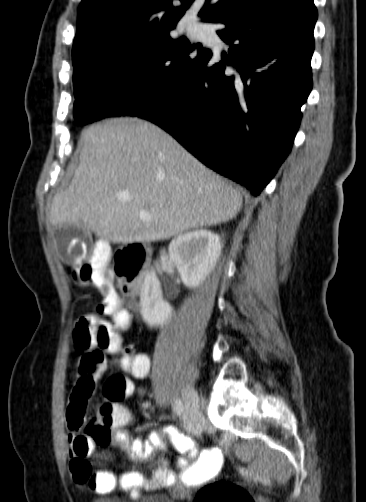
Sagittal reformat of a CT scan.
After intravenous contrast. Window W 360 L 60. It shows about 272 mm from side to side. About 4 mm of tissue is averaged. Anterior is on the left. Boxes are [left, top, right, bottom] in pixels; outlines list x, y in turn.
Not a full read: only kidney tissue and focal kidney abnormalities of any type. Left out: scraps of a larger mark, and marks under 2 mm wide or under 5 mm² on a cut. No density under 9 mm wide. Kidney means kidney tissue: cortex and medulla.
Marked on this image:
Right kidney tissue: in two parts, outline [151, 270, 156, 271, 156, 276, 160, 283, 161, 295, 163, 300, 168, 302, 173, 307, 173, 311, 168, 320, 159, 325, 151, 325, 145, 320, 141, 306, 142, 283, 150, 274] and outline [198, 230, 210, 230, 218, 234, 221, 238, 222, 246, 218, 254, 217, 261, 199, 284, 186, 285, 183, 283, 177, 271, 170, 250, 170, 244, 181, 234].